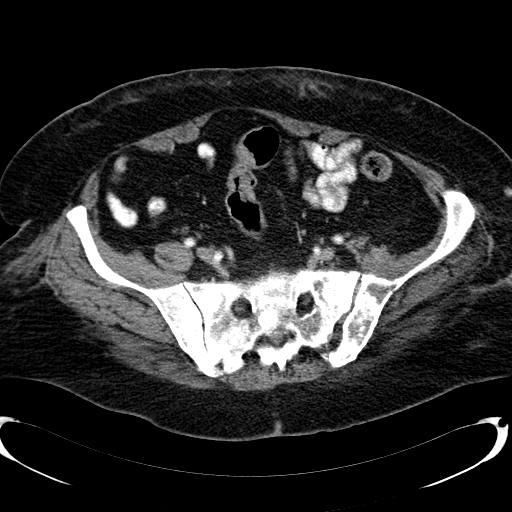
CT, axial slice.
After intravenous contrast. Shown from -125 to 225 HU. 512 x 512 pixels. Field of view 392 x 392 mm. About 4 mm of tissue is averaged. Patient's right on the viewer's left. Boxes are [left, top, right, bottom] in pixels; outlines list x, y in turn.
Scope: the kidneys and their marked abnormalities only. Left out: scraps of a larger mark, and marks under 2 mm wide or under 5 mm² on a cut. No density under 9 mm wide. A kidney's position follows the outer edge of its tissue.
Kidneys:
No kidney is on this slice, which lies roughly 10 cm below the level of the kidneys.